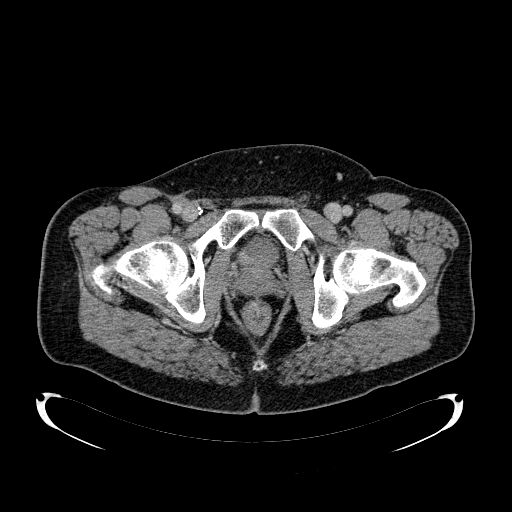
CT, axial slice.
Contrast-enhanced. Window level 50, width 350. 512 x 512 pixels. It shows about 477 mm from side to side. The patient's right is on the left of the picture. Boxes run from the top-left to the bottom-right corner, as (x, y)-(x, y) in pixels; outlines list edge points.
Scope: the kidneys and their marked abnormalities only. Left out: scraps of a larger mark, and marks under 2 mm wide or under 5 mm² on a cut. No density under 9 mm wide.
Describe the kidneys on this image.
This slice is roughly 21 cm below the level of the kidneys and shows no kidney.